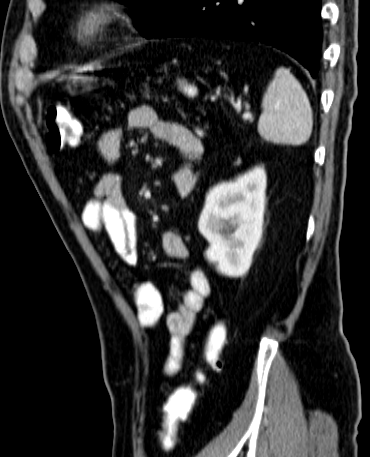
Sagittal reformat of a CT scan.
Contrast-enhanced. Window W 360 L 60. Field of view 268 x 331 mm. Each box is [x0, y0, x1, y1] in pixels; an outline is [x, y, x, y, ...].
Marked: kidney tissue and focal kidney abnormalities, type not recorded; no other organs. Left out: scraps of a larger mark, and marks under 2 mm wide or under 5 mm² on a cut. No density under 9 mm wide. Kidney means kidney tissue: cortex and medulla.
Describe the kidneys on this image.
Left kidney tissue: [196, 164, 269, 279].
No focal abnormality is marked in the left kidney on this image.